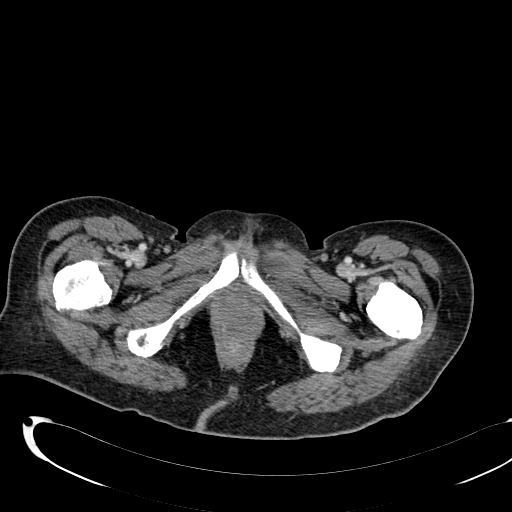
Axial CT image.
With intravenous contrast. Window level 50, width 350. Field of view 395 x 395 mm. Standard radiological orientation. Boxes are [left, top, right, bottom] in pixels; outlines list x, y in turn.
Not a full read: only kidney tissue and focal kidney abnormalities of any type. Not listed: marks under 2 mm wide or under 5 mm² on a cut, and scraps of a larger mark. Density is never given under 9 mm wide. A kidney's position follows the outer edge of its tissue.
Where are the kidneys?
The slice lies below the level of the kidneys, by roughly 18 cm; no kidney tissue is cut.
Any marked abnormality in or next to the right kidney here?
No.
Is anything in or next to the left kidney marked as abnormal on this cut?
No.